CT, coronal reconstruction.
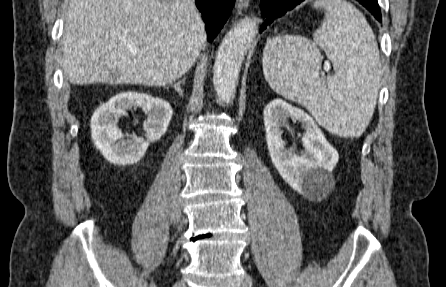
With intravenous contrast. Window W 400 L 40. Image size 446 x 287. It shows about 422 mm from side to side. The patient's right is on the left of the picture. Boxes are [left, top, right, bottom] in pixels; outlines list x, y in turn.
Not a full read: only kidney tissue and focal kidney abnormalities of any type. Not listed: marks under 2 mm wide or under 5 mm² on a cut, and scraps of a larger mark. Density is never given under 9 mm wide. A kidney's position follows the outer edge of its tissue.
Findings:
Right kidney tissue: [89, 88, 174, 167]. Left kidney tissue: outline [275, 98, 282, 98, 288, 103, 290, 103, 293, 106, 297, 106, 308, 114, 312, 119, 313, 123, 320, 128, 326, 140, 339, 154, 338, 162, 335, 166, 333, 173, 328, 173, 325, 170, 321, 170, 319, 168, 313, 168, 306, 173, 302, 180, 303, 194, 291, 187, 285, 181, 284, 178, 275, 168, 269, 154, 266, 138, 264, 111, 268, 103].
[{"finding": "lesion", "kidney": "left", "site": "lateral lower pole", "size": "36 mm", "density": "average density 10 HU, hypodense to the adjacent parenchyma (105 HU)", "location": "[301, 167, 335, 202]"}]
No focal abnormality is marked in the right kidney on this image.